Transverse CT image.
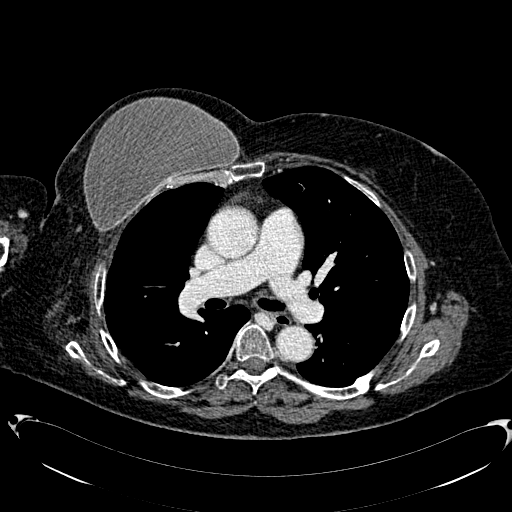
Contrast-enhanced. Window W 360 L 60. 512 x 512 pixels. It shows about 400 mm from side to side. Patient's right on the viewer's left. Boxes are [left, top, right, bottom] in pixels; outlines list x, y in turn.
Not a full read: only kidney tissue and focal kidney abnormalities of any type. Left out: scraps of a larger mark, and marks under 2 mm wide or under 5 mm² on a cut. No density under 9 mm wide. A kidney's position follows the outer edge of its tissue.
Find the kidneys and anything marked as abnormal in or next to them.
The slice lies above the level of the kidneys, by about 15 cm; no kidney tissue is cut.